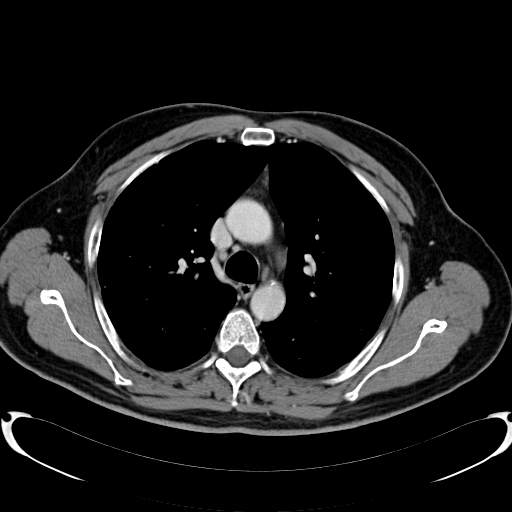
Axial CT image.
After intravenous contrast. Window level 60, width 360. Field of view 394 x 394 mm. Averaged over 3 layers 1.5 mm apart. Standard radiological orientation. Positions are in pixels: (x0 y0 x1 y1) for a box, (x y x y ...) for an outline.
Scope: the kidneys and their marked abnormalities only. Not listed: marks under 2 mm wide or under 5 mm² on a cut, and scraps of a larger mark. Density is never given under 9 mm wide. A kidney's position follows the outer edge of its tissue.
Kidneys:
This slice is about 18 cm above the level of the kidneys and shows no kidney.